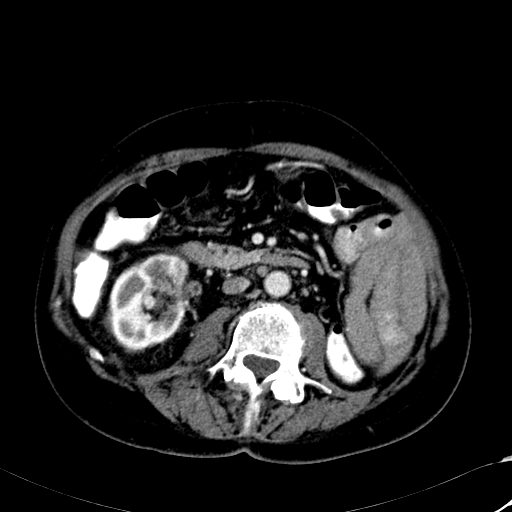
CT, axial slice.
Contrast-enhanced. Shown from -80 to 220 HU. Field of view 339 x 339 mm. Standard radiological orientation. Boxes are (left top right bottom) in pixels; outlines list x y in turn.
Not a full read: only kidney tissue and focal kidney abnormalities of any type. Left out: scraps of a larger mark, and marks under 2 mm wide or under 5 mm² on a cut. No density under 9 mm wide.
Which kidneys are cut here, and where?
Right kidney tissue: (109 253 190 352). The left kidney is absent.
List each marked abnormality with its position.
The right kidney shows no marked lesion here.